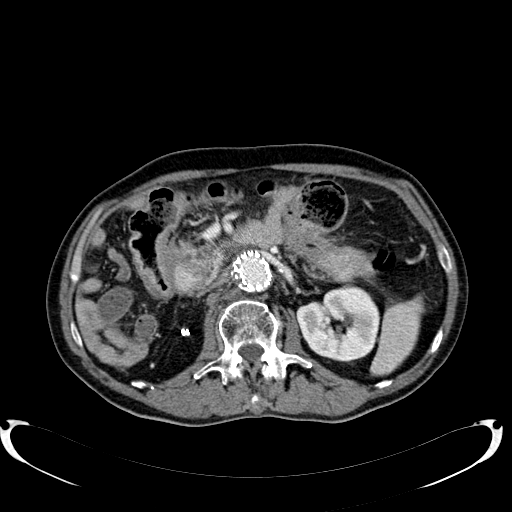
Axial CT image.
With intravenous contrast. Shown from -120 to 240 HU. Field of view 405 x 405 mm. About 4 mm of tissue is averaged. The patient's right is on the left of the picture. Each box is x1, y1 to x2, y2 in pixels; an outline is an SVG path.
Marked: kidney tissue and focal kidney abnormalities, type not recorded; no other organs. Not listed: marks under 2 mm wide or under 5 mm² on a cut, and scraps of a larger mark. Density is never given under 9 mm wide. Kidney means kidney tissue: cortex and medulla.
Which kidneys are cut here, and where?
There is no right kidney. Left kidney x1=295 y1=286 x2=381 y2=364.
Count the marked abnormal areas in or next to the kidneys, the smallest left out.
None to list on this cut.